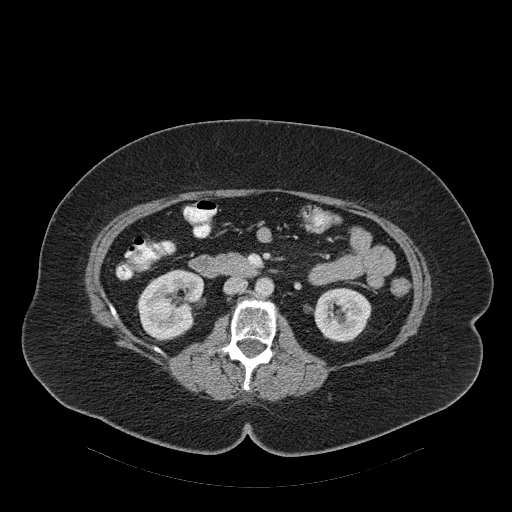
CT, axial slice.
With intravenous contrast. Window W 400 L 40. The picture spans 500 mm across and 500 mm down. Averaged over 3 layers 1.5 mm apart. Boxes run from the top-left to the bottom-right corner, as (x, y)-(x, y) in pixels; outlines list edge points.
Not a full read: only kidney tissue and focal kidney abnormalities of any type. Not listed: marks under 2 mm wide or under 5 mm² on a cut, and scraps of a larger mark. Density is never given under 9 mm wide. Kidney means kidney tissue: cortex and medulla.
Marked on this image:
Right kidney (136, 269)-(206, 341). Left kidney (313, 286)-(373, 343).
No focal abnormality is marked in either kidney on this image.